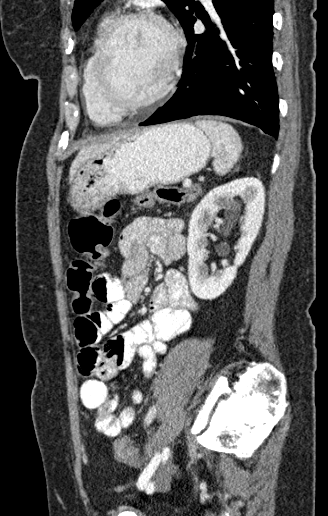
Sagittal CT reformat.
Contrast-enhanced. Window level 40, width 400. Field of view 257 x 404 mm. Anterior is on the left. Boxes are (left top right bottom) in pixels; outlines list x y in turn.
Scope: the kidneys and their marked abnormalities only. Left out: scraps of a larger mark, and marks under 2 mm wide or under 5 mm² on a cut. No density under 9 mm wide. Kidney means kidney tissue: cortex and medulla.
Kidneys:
Left kidney tissue: (185 176 267 301).
The left kidney shows no marked focal lesion here.